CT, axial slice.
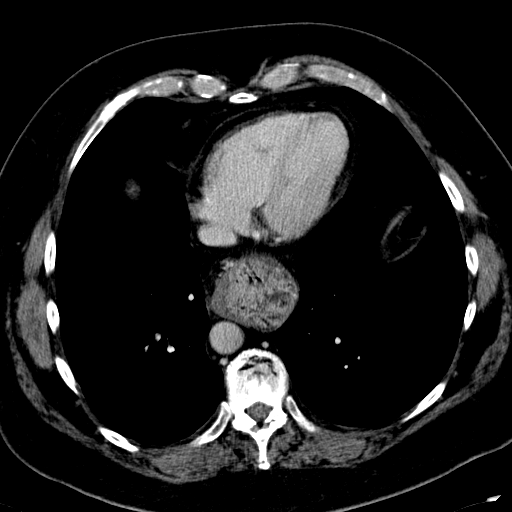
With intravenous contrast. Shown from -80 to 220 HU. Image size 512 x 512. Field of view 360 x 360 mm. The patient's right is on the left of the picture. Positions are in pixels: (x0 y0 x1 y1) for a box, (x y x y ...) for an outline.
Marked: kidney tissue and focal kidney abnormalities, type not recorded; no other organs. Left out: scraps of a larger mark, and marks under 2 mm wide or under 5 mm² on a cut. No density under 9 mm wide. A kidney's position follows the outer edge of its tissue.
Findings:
No kidney is on this slice, which lies roughly 8 cm above the level of the kidneys.